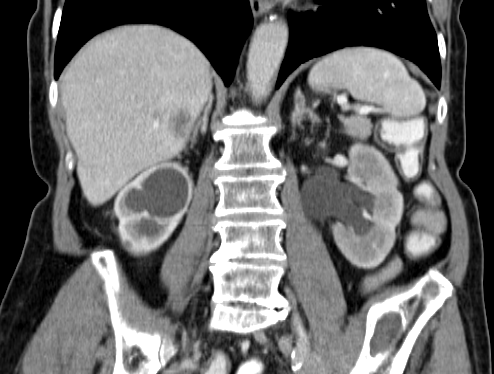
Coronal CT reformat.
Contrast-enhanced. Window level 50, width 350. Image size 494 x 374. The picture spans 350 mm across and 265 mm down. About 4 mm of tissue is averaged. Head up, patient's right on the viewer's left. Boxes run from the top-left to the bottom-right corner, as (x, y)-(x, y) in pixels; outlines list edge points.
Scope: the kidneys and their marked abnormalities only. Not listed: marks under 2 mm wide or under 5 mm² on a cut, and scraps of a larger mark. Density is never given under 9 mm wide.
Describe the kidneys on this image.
Right kidney (112, 162)-(191, 256). The left renal parenchyma is at (331, 144)-(406, 273).
Focal abnormality of the right kidney, lateral part, 10 x 7 mm, at (120, 239)-(133, 253).